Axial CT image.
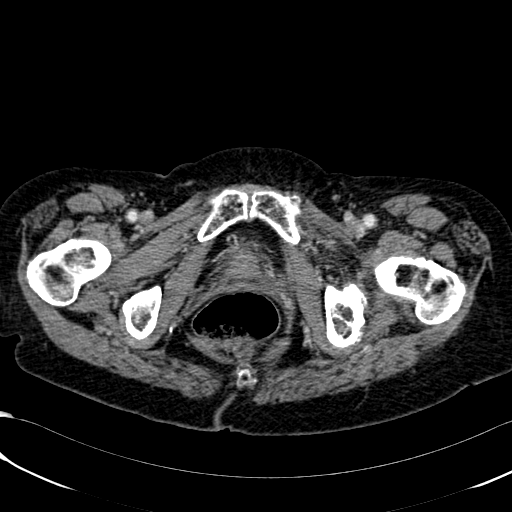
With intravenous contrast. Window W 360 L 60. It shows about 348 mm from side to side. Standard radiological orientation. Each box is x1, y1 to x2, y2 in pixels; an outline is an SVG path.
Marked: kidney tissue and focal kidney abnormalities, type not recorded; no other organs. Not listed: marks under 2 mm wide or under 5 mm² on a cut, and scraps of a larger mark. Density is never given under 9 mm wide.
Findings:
This slice is about 18 cm below the level of the kidneys and shows no kidney.